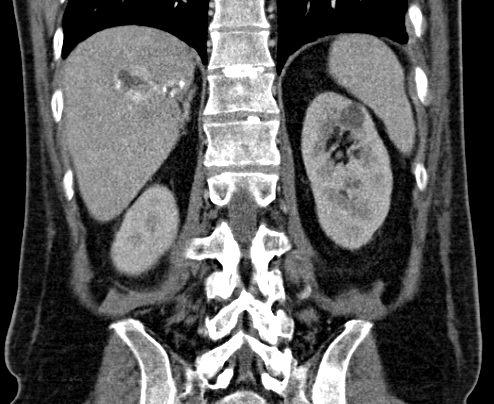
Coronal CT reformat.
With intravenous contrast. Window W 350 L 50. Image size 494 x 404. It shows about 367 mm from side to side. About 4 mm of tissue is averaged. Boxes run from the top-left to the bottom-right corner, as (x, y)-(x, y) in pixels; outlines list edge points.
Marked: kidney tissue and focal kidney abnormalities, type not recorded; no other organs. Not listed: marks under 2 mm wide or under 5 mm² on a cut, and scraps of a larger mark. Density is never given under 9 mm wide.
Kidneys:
The right renal parenchyma is at (111, 182)-(181, 275). Left kidney tissue: outline (326, 92) (336, 93) (354, 102) (340, 113) (338, 121) (341, 125) (346, 128) (350, 130) (360, 129) (362, 127) (364, 120) (364, 115) (362, 113) (362, 109) (370, 114) (374, 127) (387, 150) (391, 165) (393, 184) (389, 203) (389, 210) (385, 222) (375, 233) (369, 243) (357, 249) (347, 249) (338, 246) (324, 230) (319, 221) (314, 192) (309, 181) (305, 164) (303, 161) (302, 137) (304, 122) (308, 108) (316, 97).
Abnormality of the left kidney, lateral upper third, 20 x 19 mm, at (337, 103)-(365, 131); attenuation near 10 HU, near water density.
No abnormality is recorded in the right kidney on this cut.